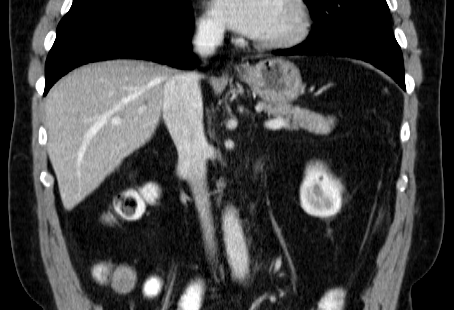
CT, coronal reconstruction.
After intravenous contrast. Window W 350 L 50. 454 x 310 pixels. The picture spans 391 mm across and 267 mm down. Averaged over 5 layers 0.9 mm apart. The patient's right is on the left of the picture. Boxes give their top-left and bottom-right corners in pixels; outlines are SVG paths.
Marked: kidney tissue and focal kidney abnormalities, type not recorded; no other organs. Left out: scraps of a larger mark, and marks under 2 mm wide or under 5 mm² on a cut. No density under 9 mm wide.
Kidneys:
The right kidney is not seen on this cut. The left renal parenchyma is at x1=297 y1=160 x2=344 y2=220.
Abnormality of the left kidney, at x1=318 y1=174 x2=325 y2=182; only its edge is cut here.